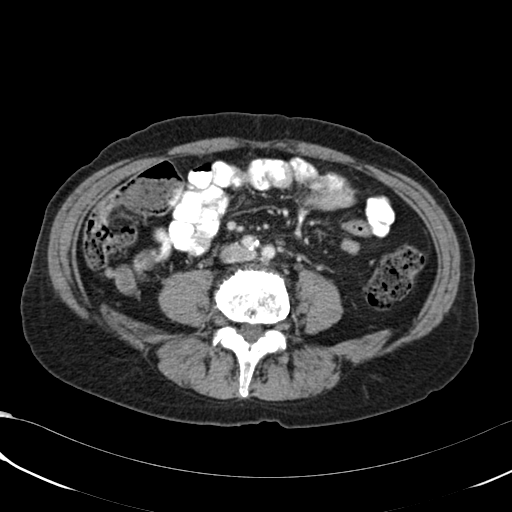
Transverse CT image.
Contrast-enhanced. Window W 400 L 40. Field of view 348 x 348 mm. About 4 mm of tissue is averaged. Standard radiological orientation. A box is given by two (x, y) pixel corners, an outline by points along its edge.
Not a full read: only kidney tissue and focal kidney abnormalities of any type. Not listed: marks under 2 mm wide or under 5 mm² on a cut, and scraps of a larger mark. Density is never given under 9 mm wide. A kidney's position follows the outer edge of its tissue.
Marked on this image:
No kidney is on this slice, which lies less than 3 cm below the level of the kidneys.